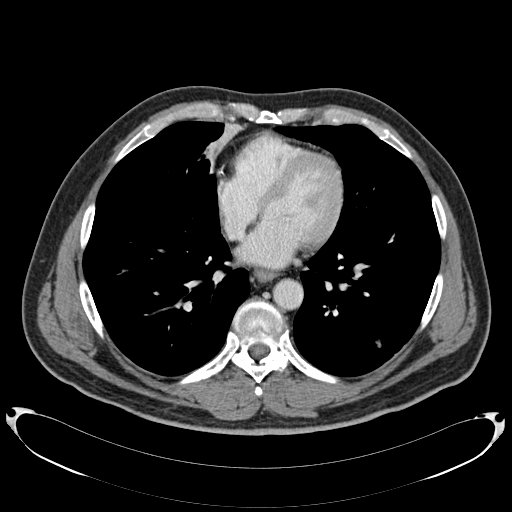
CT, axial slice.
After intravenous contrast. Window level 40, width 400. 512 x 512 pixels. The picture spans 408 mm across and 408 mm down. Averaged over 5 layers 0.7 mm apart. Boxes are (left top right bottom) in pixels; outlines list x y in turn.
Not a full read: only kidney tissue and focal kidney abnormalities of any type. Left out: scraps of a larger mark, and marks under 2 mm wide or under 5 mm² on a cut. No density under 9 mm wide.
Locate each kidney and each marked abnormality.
No kidney is on this slice, which lies about 13 cm above the level of the kidneys.